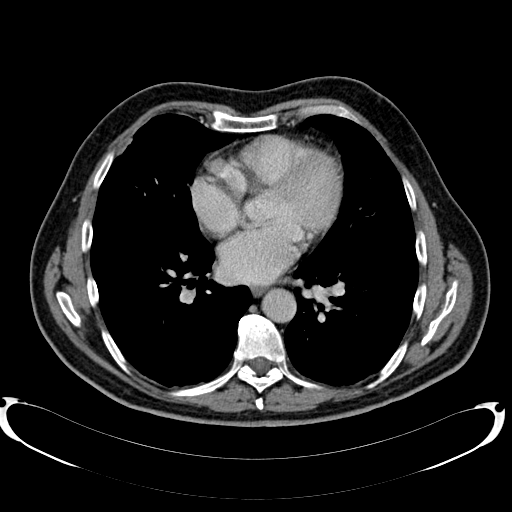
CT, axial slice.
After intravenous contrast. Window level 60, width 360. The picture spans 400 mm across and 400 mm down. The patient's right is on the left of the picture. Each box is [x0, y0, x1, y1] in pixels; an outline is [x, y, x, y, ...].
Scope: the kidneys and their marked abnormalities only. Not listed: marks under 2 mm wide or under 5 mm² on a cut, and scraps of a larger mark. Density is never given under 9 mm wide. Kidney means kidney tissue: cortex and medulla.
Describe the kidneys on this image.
This slice is roughly 9 cm above the level of the kidneys and shows no kidney.